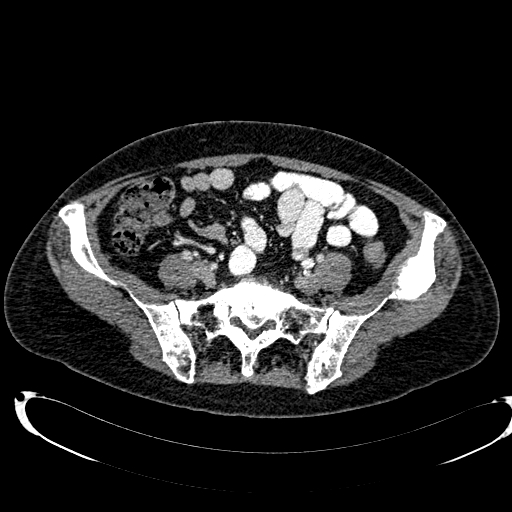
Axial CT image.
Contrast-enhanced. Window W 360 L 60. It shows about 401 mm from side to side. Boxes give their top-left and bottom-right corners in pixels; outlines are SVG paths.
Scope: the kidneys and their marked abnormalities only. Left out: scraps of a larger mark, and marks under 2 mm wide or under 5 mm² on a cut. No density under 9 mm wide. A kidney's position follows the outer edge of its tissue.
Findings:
The slice lies below the level of the kidneys, by roughly 3 cm; no kidney tissue is cut.